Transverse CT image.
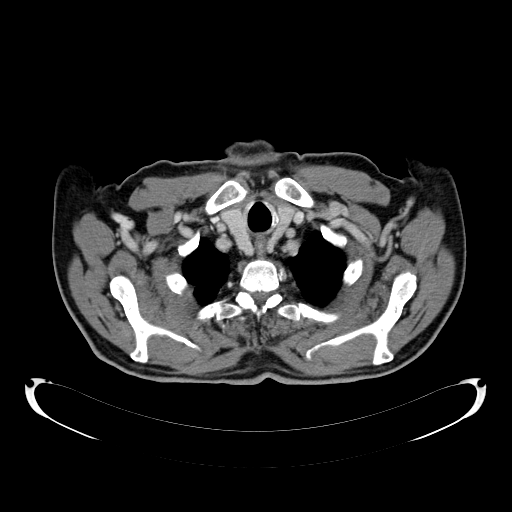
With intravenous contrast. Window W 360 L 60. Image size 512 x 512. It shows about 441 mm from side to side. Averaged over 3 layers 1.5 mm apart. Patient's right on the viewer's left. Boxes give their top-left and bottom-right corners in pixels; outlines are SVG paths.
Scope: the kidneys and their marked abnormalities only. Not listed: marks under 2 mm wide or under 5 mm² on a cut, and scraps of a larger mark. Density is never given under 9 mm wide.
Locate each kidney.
No kidney is on this slice, which lies about 26 cm above the level of the kidneys.
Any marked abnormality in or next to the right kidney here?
No.
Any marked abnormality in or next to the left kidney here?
No.